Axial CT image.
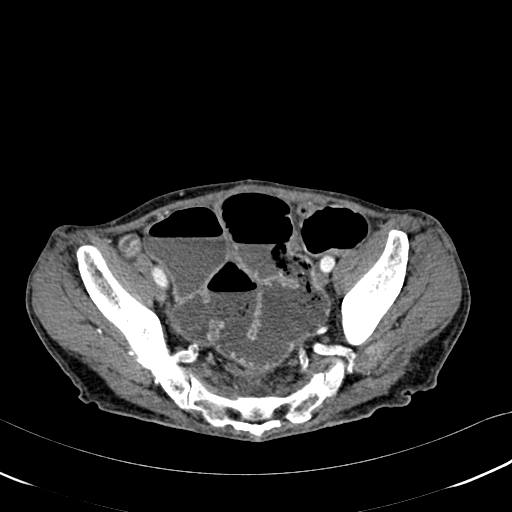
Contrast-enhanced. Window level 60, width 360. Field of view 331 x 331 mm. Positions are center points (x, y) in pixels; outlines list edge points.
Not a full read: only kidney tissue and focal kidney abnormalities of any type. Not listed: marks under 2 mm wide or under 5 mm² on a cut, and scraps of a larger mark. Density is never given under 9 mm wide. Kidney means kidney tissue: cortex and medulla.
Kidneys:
No kidney is on this slice, which lies about 14 cm below the level of the kidneys.